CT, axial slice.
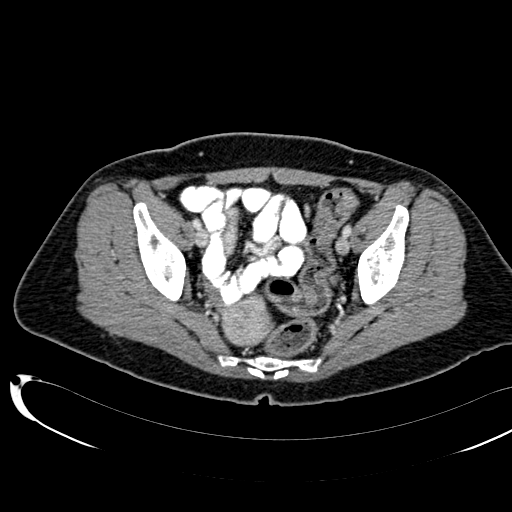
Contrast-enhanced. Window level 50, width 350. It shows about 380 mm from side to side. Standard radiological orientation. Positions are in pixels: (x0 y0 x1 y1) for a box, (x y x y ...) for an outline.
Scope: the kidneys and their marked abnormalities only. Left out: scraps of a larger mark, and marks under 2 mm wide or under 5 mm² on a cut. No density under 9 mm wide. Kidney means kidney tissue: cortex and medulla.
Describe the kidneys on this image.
This slice is roughly 13 cm below the level of the kidneys and shows no kidney.